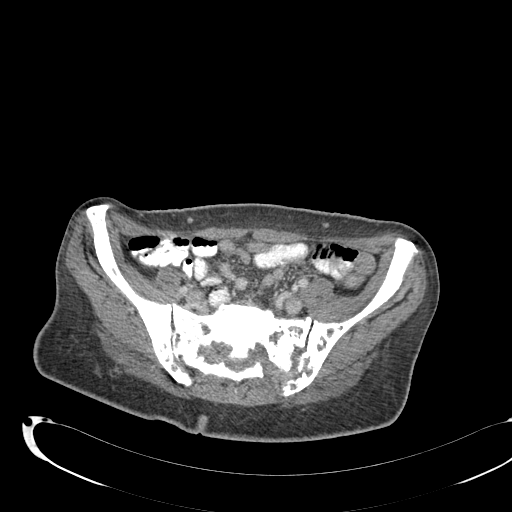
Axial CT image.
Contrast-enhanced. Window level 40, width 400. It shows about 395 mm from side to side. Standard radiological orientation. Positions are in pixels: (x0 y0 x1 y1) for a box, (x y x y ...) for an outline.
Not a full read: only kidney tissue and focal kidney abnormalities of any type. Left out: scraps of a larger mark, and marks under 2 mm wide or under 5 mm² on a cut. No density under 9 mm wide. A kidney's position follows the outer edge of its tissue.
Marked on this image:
The slice lies below the level of the kidneys, by roughly 5 cm; no kidney tissue is cut.